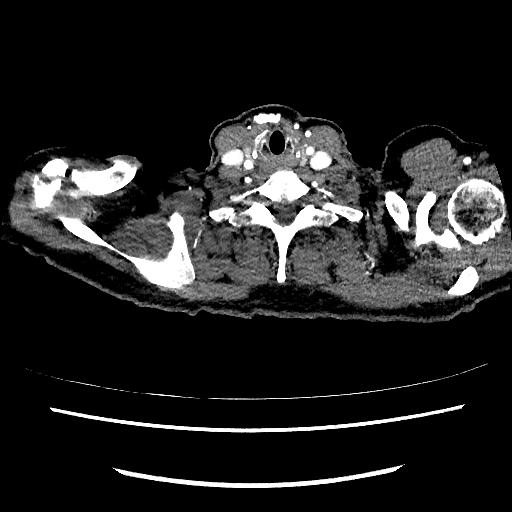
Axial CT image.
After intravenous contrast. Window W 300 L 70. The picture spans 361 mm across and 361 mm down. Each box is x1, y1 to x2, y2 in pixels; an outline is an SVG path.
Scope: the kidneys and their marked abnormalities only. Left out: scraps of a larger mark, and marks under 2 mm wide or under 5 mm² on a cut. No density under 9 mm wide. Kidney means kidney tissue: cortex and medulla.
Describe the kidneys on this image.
The slice lies above the level of the kidneys, by about 24 cm; no kidney tissue is cut.